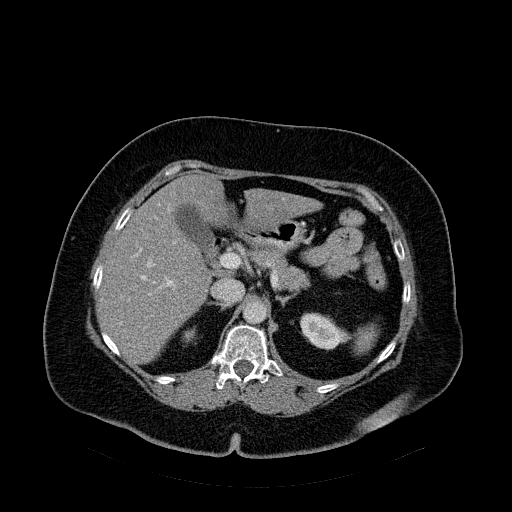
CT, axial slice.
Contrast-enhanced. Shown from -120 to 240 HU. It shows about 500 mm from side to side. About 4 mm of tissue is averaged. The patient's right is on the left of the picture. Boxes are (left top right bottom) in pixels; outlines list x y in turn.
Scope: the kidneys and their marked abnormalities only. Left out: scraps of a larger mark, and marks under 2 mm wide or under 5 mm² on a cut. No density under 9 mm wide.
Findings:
The right renal parenchyma is at (184 329 195 341). Left kidney (299 311 348 351); the slice crosses its upper pole.
No focal abnormality is marked in either kidney on this image.